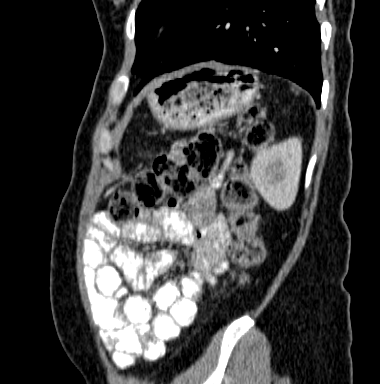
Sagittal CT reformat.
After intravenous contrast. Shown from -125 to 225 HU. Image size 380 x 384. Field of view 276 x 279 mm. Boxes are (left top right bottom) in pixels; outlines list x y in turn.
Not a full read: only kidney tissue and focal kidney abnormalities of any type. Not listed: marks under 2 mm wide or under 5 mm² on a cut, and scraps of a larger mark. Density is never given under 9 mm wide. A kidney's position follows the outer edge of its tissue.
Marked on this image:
Left kidney tissue: outline (287 138 298 138 301 143 301 171 299 182 297 185 296 200 288 210 277 211 270 204 267 204 248 177 253 168 255 157 264 147 278 145).
No focal abnormality is marked in the left kidney on this image.